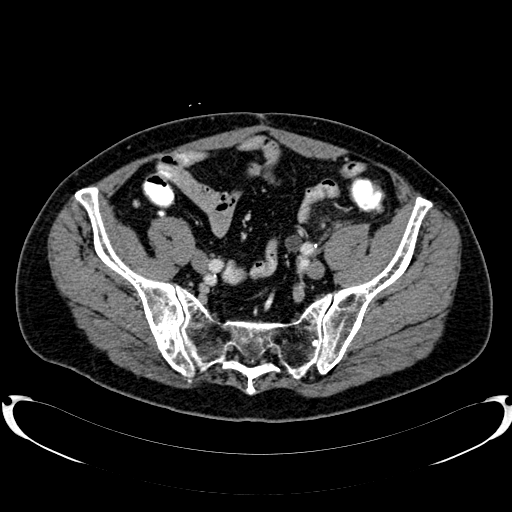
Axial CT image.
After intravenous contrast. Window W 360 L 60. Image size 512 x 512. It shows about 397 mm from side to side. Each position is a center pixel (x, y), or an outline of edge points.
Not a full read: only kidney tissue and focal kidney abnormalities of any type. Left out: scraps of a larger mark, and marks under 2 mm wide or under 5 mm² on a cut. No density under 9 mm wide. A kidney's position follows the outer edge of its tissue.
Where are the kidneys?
This slice is about 9 cm below the level of the kidneys and shows no kidney.
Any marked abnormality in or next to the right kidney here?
No.
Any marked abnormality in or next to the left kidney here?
No.